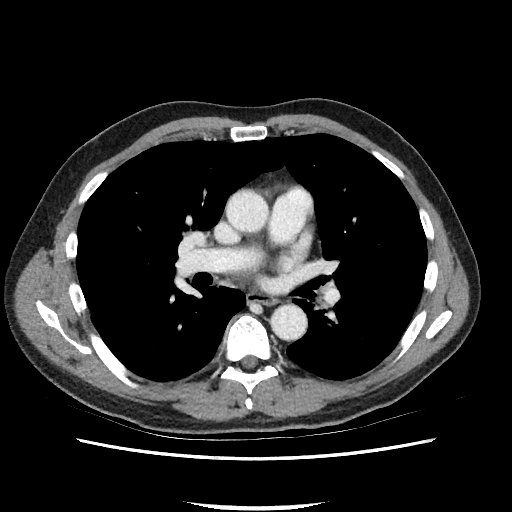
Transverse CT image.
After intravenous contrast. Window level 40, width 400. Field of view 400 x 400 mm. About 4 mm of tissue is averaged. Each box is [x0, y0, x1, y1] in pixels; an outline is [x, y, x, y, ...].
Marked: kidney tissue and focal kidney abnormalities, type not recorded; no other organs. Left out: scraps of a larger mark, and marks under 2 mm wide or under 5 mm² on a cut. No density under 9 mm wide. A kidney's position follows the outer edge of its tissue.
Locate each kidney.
This slice is roughly 14 cm above the level of the kidneys and shows no kidney.
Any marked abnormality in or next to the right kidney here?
No.
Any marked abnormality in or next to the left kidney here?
No.